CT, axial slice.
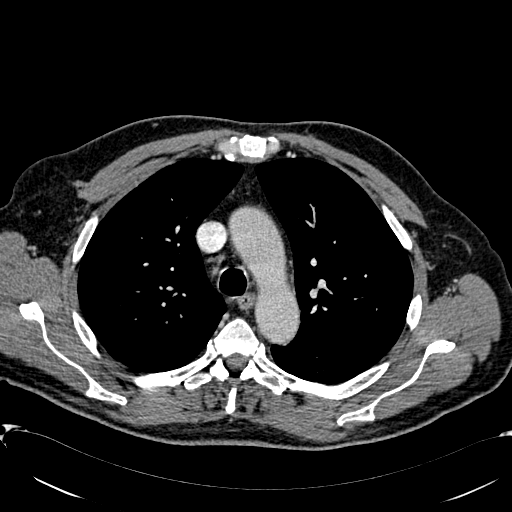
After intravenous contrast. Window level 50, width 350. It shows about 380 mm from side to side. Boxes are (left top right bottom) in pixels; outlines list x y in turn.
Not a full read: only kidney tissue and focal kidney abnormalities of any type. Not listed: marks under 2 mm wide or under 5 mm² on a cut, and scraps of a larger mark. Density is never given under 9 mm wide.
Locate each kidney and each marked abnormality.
The slice lies above the level of the kidney, by roughly 21 cm; no kidney tissue is cut.